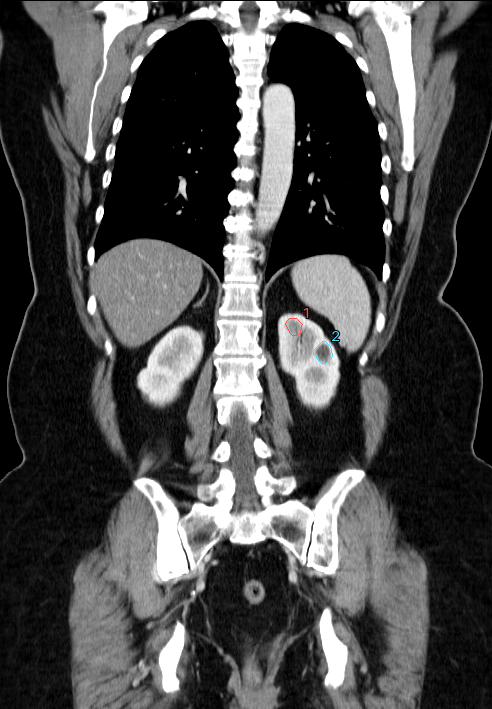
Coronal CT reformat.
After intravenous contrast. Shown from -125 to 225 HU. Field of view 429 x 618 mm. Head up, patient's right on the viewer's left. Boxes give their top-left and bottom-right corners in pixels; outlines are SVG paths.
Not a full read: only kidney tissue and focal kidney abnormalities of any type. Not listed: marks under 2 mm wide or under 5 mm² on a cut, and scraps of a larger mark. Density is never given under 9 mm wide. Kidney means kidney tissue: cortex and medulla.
Right kidney x1=136 y1=324 x2=205 y2=407. The left renal parenchyma is at x1=277 y1=310 x2=341 y2=410.
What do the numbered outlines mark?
1. Abnormality of the left kidney, upper pole, 1.4 x 1.1 cm, attenuation near 70 HU, darker than the nearby kidney tissue (about 150 HU).
2. Abnormality of the left kidney, lateral part, 1.6 x 1.4 cm, average density 20 HU, lower than the kidney tissue beside it (about 170 HU).